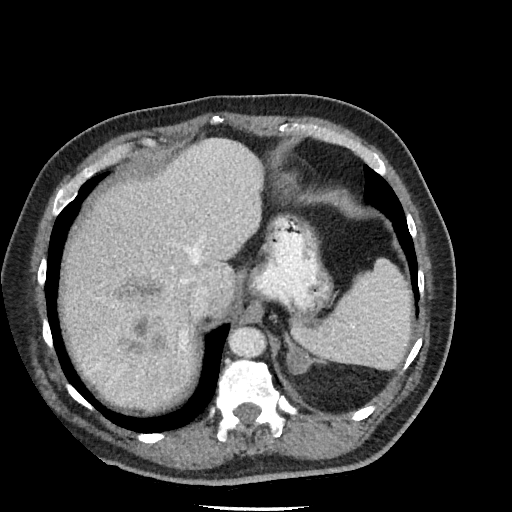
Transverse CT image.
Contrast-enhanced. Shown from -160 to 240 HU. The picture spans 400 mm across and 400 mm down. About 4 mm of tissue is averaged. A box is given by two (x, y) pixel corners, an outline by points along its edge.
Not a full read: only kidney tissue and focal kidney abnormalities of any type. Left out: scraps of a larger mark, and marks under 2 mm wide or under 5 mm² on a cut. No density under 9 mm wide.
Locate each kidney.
The slice lies above the level of the kidney, by less than 3 cm; no kidney tissue is cut.
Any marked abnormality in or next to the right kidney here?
No.
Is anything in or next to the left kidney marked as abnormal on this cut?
No.